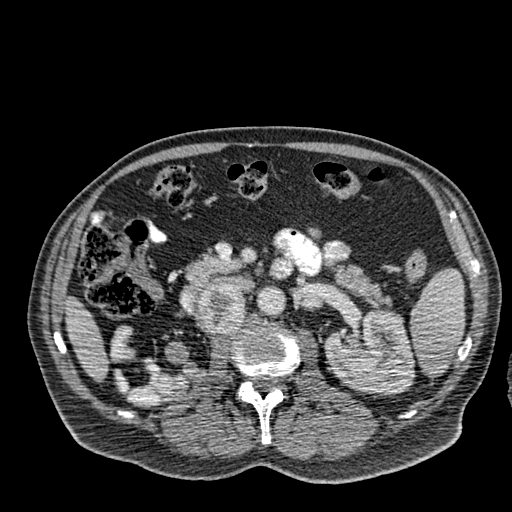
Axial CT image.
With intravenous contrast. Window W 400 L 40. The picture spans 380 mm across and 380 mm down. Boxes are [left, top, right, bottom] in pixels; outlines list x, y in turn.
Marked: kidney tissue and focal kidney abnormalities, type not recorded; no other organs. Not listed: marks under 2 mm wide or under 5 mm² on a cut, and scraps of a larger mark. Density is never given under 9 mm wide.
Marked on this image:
Right kidney [195, 281, 248, 336], as outlined; it is close to the midline and possibly not kidney. Left kidney [324, 310, 417, 397], cut through its interpolar region.
No focal lesion is recorded in either kidney on this cut.